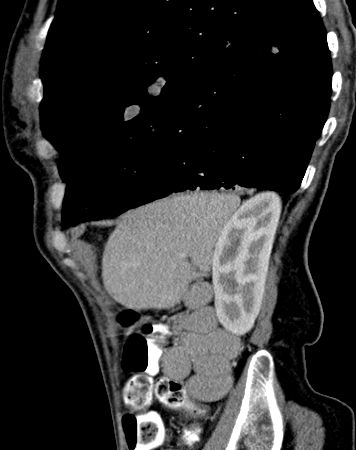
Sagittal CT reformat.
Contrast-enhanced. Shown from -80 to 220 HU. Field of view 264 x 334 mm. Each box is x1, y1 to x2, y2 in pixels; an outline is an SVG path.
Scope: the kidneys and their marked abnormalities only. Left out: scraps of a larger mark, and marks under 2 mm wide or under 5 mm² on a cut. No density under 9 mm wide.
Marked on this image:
Left kidney tissue: x1=210 y1=191 x2=283 y2=337.
No focal abnormality is marked in the left kidney on this image.